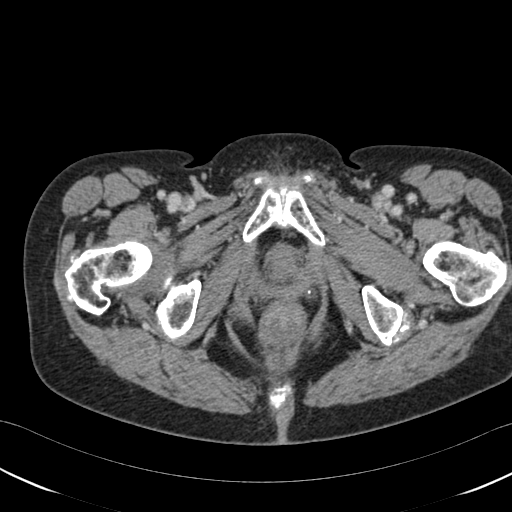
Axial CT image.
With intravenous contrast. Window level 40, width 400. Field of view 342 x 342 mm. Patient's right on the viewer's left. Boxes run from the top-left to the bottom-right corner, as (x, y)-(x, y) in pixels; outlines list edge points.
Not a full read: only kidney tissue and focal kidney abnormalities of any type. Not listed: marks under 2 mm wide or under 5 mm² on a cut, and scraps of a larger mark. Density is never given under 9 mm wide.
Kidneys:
No kidney is on this slice, which lies roughly 16 cm below the level of the kidneys.